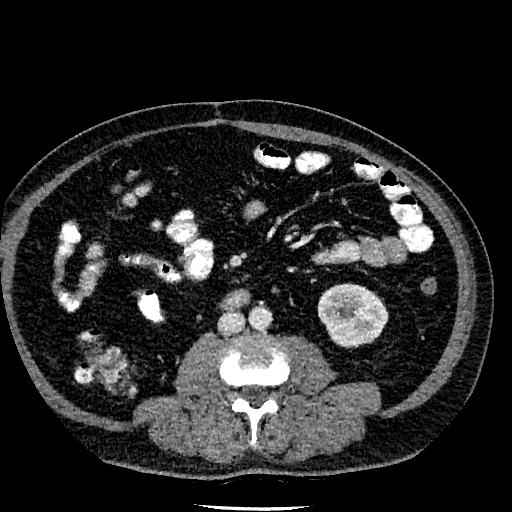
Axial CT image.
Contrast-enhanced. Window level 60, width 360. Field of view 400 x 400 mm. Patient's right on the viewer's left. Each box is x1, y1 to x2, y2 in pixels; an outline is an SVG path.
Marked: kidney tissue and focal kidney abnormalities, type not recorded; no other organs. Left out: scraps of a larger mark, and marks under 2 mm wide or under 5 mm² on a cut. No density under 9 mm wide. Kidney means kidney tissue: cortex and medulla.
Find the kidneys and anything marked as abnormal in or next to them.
No right kidney on this image. Left kidney tissue: x1=316 y1=282 x2=389 y2=348; the slice crosses its lower pole.
No focal abnormality is marked in the left kidney on this image.